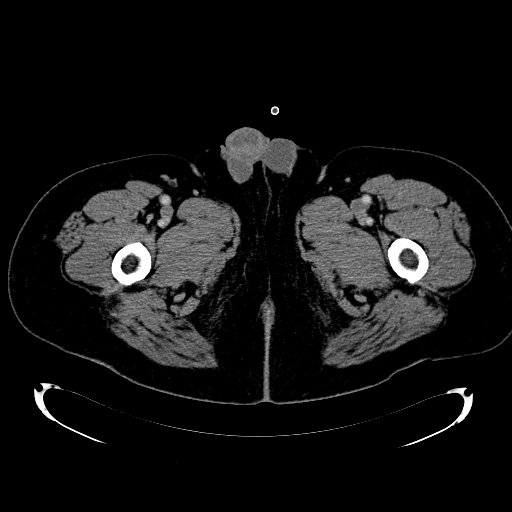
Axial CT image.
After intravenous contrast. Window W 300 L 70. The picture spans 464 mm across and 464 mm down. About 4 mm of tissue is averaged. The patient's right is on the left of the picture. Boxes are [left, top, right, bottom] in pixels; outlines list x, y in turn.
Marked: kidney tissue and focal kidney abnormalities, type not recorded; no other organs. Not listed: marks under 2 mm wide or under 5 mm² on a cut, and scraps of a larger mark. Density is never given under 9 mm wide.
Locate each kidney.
No kidney is on this slice, which lies roughly 27 cm below the level of the kidneys.
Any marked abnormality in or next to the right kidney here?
No.
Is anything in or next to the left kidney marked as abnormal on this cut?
No.